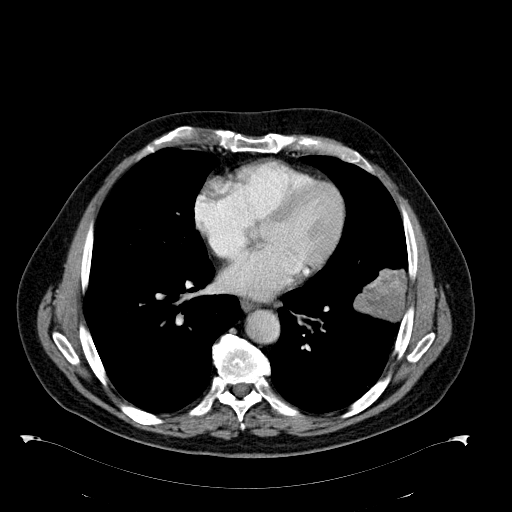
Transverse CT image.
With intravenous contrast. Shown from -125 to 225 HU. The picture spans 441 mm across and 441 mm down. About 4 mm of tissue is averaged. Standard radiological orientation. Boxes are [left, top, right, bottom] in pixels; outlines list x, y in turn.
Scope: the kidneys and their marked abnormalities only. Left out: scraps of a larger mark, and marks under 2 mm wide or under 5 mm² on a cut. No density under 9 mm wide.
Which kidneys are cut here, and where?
No kidney is on this slice, which lies about 8 cm above the level of the kidneys.
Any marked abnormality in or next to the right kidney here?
No.
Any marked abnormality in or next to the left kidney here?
No.